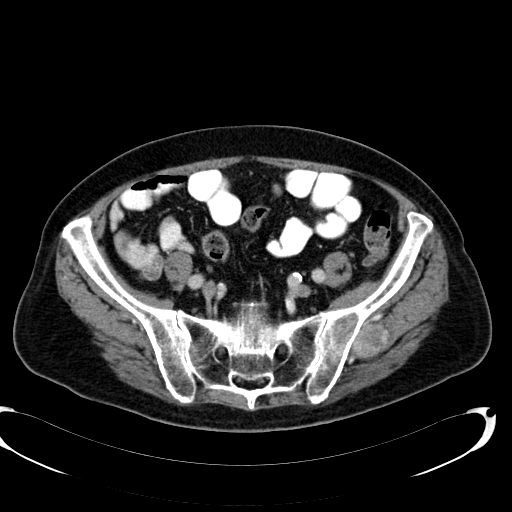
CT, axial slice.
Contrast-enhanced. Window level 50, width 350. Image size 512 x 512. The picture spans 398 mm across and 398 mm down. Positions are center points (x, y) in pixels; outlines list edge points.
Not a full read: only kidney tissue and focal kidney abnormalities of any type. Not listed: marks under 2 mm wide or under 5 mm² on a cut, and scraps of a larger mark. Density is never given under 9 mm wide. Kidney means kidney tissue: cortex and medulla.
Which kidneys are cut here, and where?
No kidney is on this slice, which lies about 10 cm below the level of the kidneys.
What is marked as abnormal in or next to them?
None.